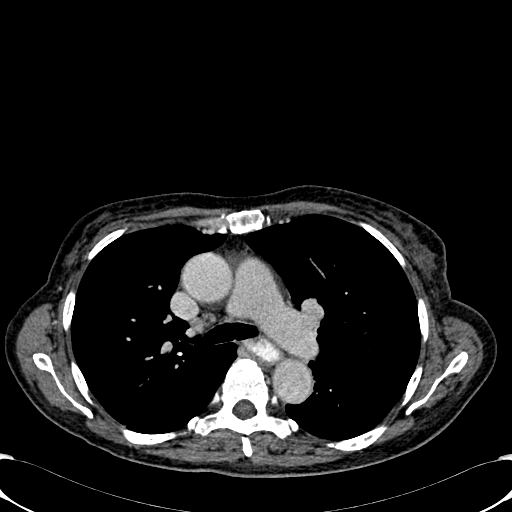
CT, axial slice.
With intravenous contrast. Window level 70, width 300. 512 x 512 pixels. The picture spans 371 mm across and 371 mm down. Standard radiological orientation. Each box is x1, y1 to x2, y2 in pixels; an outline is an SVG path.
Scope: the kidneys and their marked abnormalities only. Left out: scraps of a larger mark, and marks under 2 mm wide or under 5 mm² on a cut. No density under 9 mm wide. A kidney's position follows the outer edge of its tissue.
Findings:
This slice is roughly 20 cm above the level of the kidneys and shows no kidney.